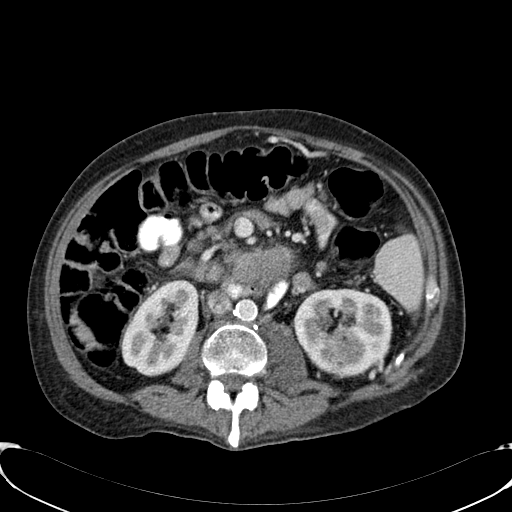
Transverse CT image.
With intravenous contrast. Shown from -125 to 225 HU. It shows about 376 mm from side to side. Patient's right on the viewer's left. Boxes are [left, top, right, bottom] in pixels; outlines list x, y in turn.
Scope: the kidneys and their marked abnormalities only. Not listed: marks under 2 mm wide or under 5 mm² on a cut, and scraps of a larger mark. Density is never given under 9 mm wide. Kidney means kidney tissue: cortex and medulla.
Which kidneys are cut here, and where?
Right kidney tissue: [120, 279, 200, 378]. Left kidney [293, 287, 393, 376], at the level of its lower pole.
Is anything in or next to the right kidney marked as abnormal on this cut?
No. The right kidney shows no marked focal abnormality here.
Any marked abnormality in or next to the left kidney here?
No. No focal abnormality is marked in the left kidney on this image.